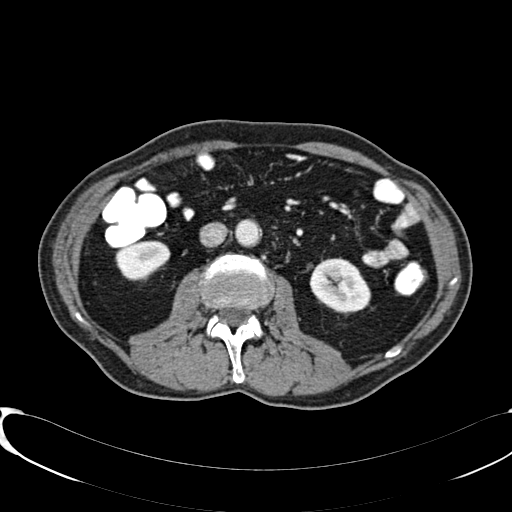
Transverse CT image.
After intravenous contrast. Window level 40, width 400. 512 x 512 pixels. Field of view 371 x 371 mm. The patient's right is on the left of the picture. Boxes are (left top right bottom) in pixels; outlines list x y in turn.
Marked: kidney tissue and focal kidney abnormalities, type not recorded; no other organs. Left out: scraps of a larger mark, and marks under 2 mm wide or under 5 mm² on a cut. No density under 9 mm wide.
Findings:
Right kidney tissue: outline (144 242 159 242 164 244 170 251 170 257 168 258 166 264 158 269 156 272 154 272 152 275 147 277 145 280 128 279 124 276 123 271 120 269 117 254 121 250 131 246 132 244); the slice crosses its lower pole. Left kidney tissue: outline (333 258 341 258 345 261 351 262 354 266 356 266 359 269 364 281 370 288 370 302 368 303 366 308 356 312 335 311 329 306 323 304 313 294 311 287 311 277 313 270 320 262 325 261 326 259), at the level of its lower pole.
No focal abnormality is marked in either kidney on this image.